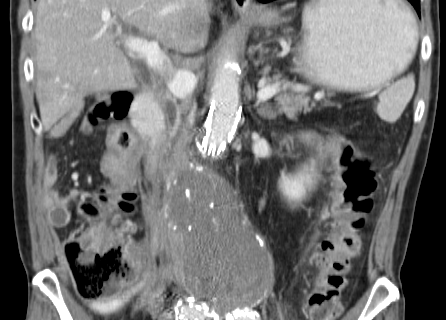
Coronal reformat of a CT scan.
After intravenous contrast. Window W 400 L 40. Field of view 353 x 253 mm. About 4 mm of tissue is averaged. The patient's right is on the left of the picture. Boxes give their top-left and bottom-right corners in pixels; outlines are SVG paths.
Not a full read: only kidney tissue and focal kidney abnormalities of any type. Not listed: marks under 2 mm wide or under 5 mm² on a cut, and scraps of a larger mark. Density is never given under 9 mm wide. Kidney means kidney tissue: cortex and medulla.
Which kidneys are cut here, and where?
No right kidney on this image. Left kidney tissue: x1=278 y1=167 x2=316 y2=201.
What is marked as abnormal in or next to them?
No focal abnormality is recorded in the left kidney on this cut.